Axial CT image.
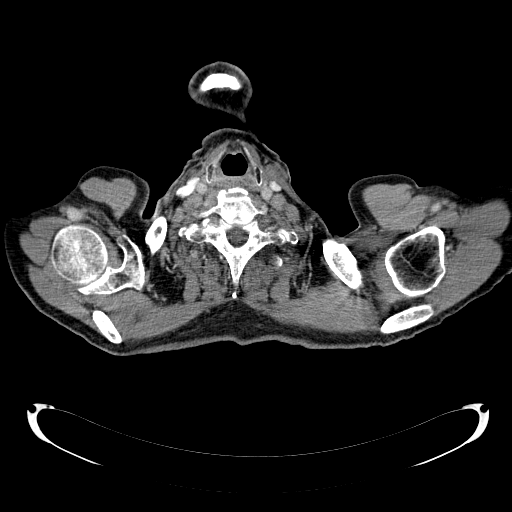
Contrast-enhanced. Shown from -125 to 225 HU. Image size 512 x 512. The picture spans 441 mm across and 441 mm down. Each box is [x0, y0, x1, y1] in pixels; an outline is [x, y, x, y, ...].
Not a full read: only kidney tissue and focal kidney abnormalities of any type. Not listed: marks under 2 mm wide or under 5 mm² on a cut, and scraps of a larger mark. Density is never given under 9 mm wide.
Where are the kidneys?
No kidney is on this slice, which lies about 28 cm above the level of the kidneys.
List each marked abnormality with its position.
None.